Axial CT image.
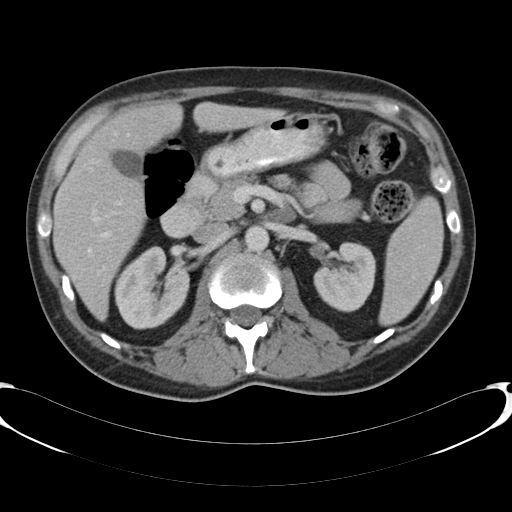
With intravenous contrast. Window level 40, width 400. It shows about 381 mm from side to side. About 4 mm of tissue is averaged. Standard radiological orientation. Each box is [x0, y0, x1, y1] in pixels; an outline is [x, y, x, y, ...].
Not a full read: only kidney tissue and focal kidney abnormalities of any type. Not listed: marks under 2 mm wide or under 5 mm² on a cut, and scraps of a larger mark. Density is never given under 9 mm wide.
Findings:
Right kidney tissue: outline [152, 247, 159, 247, 163, 250, 165, 255, 165, 268, 157, 276, 156, 285, 153, 287, 152, 292, 155, 293, 157, 296, 162, 296, 165, 289, 167, 288, 169, 275, 177, 269, 184, 269, 185, 272, 188, 274, 188, 276, 190, 277, 190, 286, 183, 304, 163, 324, 151, 328, 136, 329, 126, 323, 125, 319, 122, 317, 120, 309, 118, 308, 115, 291, 117, 288, 118, 280, 120, 279, 121, 274, 124, 272, 126, 267, 130, 263, 135, 261, 141, 254, 151, 249]. Left kidney tissue: outline [344, 242, 357, 243, 358, 245, 367, 247, 375, 258, 374, 288, 372, 289, 372, 292, 366, 302, 364, 303, 364, 305, 361, 308, 354, 310, 353, 312, 343, 312, 342, 310, 333, 308, 332, 306, 327, 304, 318, 294, 316, 287, 314, 286, 313, 279, 316, 271, 322, 269, 323, 267, 328, 267, 329, 269, 337, 271, 340, 274, 346, 274, 352, 269, 352, 264, 350, 262, 344, 261, 339, 253, 341, 243], cut through its mid portion.
No lesion is recorded in either kidney on this cut.